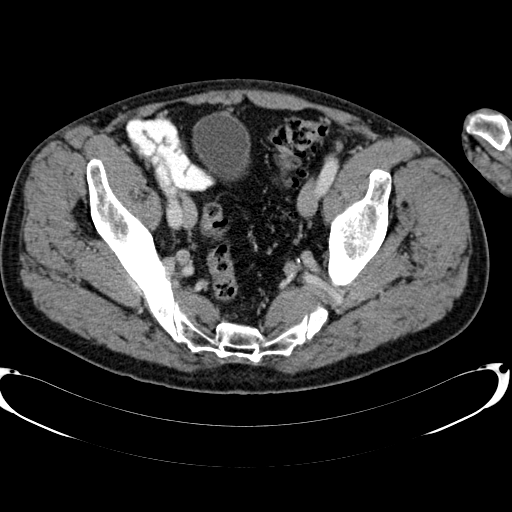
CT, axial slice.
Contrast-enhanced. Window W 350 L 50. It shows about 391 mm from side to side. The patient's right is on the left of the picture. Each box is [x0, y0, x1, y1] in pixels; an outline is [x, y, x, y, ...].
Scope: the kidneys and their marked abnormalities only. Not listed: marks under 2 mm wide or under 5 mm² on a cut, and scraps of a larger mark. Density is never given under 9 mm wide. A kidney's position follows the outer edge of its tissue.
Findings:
The slice lies below the level of the kidneys, by about 12 cm; no kidney tissue is cut.